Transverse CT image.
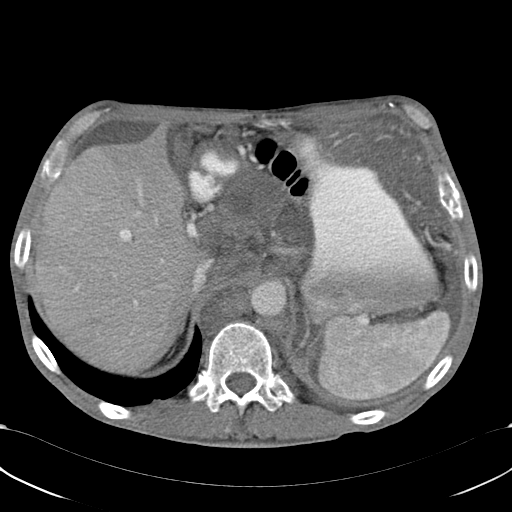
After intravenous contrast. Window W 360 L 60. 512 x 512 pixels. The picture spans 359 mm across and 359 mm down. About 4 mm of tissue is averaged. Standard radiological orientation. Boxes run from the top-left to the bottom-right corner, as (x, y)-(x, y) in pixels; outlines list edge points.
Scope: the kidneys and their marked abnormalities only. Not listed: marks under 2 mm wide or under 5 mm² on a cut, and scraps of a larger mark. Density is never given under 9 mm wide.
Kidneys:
This slice is roughly 3 cm above the level of the kidney and shows no kidney.